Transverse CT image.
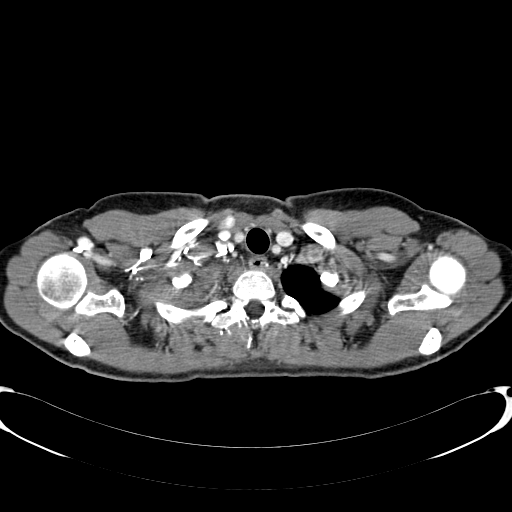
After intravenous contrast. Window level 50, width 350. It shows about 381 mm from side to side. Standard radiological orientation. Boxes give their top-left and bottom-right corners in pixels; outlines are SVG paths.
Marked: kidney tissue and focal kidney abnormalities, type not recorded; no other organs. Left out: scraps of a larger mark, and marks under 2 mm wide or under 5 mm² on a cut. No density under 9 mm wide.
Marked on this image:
The slice lies above the level of the kidneys, by roughly 24 cm; no kidney tissue is cut.